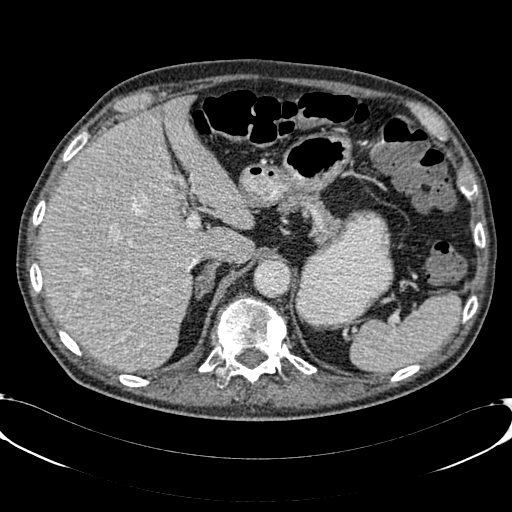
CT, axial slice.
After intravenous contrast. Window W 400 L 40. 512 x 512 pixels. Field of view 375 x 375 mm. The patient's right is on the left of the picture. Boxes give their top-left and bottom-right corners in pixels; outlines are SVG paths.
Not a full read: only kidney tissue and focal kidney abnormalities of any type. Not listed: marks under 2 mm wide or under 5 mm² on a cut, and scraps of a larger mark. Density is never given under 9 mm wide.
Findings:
The slice lies above the level of the kidneys, by less than 3 cm; no kidney tissue is cut.